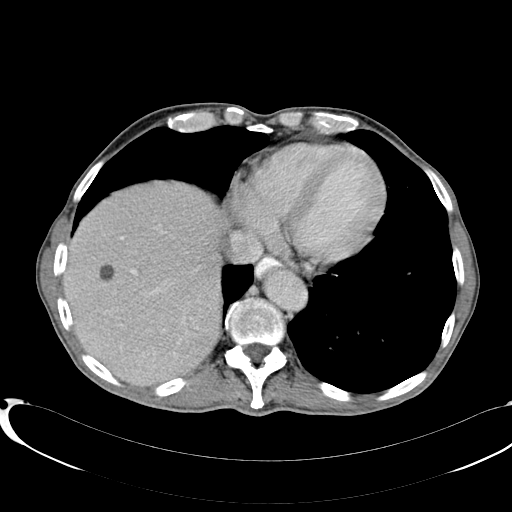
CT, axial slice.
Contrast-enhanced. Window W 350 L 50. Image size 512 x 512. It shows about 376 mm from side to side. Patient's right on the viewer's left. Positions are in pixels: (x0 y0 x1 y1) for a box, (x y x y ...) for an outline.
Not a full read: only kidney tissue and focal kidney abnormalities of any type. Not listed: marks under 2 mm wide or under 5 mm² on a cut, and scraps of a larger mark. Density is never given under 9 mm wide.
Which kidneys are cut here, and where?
No kidney is on this slice, which lies about 4 cm above the level of the kidneys.
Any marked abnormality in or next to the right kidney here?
No.
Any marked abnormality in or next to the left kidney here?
No.